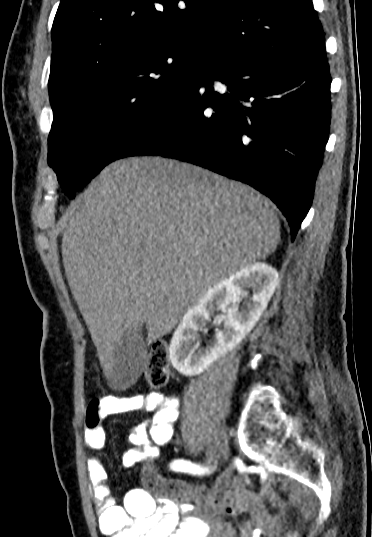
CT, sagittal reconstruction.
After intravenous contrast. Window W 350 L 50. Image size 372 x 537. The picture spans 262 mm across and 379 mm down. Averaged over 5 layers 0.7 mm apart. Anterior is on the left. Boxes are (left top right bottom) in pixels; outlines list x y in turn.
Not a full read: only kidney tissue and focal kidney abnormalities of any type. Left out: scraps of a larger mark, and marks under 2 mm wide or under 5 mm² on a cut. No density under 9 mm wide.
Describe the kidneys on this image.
The right renal parenchyma is at (168 261 281 377).
No focal abnormality is marked in the right kidney on this image.